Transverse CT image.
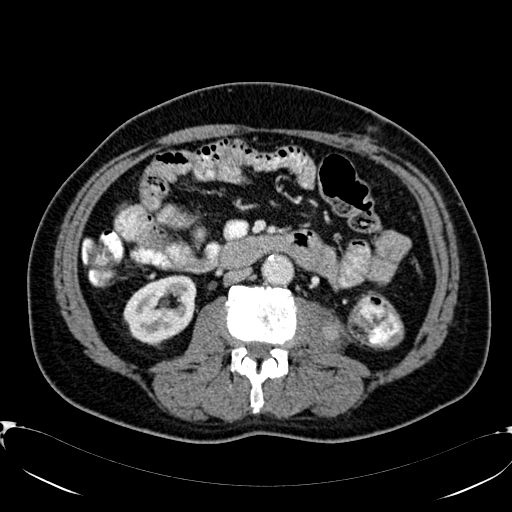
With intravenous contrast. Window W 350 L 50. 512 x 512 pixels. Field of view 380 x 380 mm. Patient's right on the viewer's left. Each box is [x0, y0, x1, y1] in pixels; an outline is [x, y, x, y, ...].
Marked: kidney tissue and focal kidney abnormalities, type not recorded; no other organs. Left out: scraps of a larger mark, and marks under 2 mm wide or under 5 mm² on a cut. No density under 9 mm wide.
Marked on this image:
Right kidney tissue: outline [172, 276, 186, 276, 186, 278, 190, 280, 196, 287, 195, 308, 193, 310, 191, 319, 182, 330, 168, 338, 155, 343, 144, 341, 133, 334, 129, 322, 126, 320, 125, 317, 124, 318, 125, 309, 131, 299, 142, 289, 158, 282, 159, 280, 167, 279, 168, 277], cut through its lower pole. There is no left kidney.
No focal abnormality is marked in the right kidney on this image.